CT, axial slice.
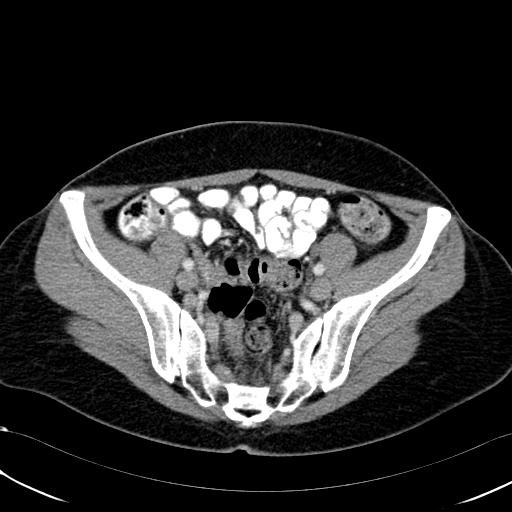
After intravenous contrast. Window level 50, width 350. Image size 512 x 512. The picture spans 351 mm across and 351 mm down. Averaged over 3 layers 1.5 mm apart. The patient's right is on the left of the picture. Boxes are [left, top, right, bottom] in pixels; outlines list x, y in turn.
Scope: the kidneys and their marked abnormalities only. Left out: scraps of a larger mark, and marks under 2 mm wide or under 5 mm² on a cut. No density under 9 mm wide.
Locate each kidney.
No kidney is on this slice, which lies roughly 9 cm below the level of the kidneys.
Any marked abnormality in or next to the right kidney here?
No.
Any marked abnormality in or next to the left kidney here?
No.